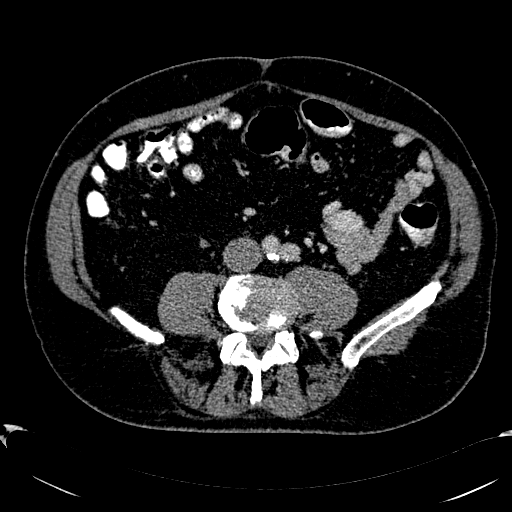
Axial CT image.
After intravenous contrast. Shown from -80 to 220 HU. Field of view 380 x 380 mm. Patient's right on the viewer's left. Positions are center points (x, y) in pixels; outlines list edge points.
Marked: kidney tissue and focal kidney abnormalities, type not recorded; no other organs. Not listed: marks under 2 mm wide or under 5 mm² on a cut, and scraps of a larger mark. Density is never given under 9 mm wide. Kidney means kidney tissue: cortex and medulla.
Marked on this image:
No kidney is on this slice, which lies roughly 3 cm below the level of the kidney.